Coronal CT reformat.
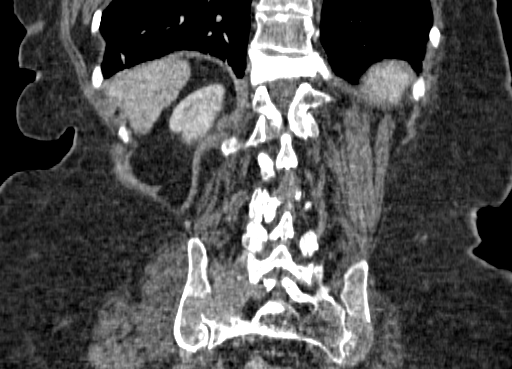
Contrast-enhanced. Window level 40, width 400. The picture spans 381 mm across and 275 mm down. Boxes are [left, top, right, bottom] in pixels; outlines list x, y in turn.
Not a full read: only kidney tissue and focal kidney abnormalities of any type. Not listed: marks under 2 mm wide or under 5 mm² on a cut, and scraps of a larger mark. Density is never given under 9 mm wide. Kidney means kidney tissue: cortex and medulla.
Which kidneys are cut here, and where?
Right kidney tissue: [167, 83, 228, 145]. No left kidney on this image.
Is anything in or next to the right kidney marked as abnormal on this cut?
No. No focal abnormality is marked in the right kidney on this image.
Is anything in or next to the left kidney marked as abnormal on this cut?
No.